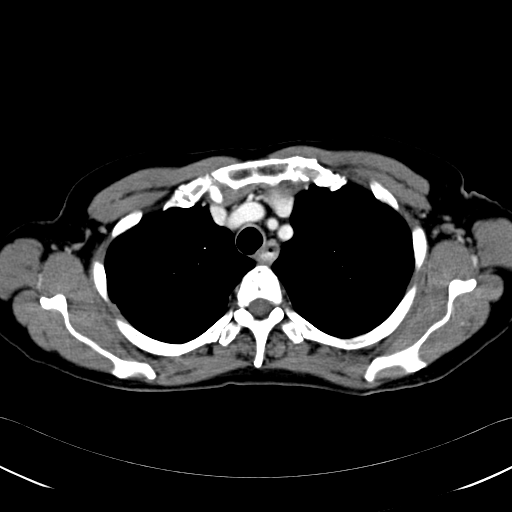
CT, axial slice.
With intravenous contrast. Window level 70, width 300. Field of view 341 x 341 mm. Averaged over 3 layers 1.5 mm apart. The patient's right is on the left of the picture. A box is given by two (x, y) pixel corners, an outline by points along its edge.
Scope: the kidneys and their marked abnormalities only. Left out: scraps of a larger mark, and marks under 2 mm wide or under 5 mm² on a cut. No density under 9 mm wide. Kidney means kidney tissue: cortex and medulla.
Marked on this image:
This slice is about 19 cm above the level of the kidneys and shows no kidney.